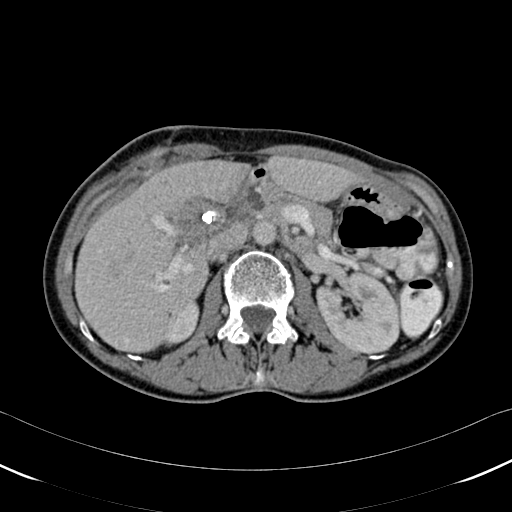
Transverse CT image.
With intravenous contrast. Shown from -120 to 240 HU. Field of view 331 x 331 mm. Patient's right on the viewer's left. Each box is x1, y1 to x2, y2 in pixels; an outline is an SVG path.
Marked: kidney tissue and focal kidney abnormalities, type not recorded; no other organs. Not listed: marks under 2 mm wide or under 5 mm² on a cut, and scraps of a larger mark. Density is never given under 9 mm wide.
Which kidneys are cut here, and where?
The right renal parenchyma is at x1=162 y1=301 x2=200 y2=345, at the level of its upper pole. Left kidney x1=315 y1=271 x2=401 y2=355, at the level of its interpolar region.
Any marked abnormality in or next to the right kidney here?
No. No focal abnormality is marked in the right kidney on this image.
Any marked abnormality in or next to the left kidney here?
No. The left kidney shows no marked lesion here.